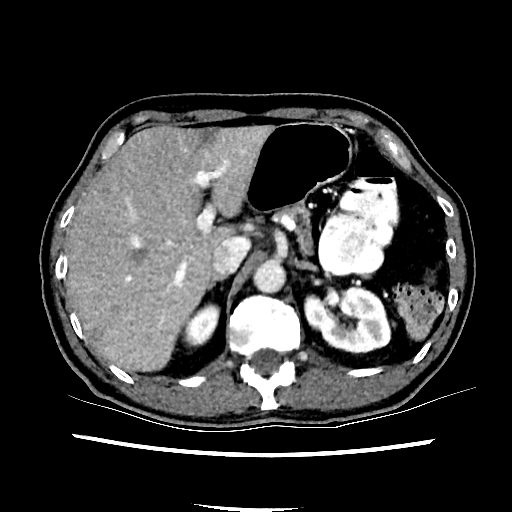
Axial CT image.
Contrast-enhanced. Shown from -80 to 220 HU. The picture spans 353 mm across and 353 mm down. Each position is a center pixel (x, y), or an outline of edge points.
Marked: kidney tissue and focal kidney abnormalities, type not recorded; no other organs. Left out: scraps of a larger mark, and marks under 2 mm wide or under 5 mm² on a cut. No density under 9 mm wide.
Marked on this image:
Right kidney tissue: outline (206, 306) (218, 307) (219, 314) (218, 322) (216, 323) (215, 329) (213, 330) (210, 338) (207, 339) (203, 344) (190, 344) (186, 339) (187, 323) (194, 315) (196, 315) (203, 307), cut through its upper pole. Left kidney tissue: outline (350, 287) (358, 287) (359, 289) (368, 290) (369, 292) (376, 294) (379, 297) (381, 304) (384, 307) (384, 311) (386, 312) (386, 317) (387, 321) (389, 322) (390, 328) (390, 340) (384, 347) (377, 348) (376, 350) (370, 351) (368, 353) (354, 353) (346, 350) (341, 350) (340, 348) (336, 348) (333, 345) (329, 344) (323, 338) (322, 333) (315, 326) (313, 326) (307, 319) (305, 309) (306, 299) (309, 296) (315, 296) (321, 300) (326, 312) (330, 316) (334, 316) (334, 318) (337, 321) (340, 323) (344, 323) (346, 326) (354, 326) (357, 322) (357, 319) (353, 318) (348, 310) (345, 299) (346, 290), cut through its interpolar region.
No focal abnormality is marked in either kidney on this image.